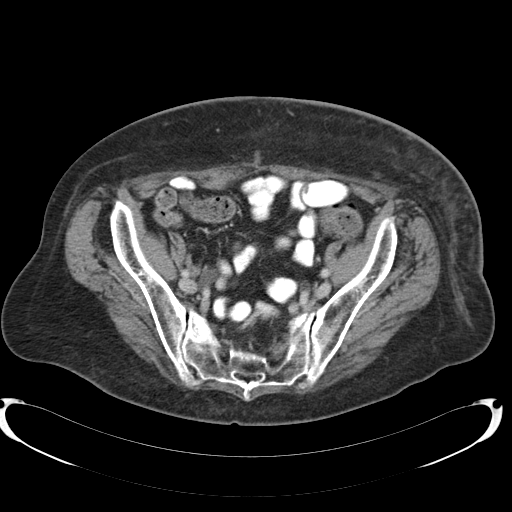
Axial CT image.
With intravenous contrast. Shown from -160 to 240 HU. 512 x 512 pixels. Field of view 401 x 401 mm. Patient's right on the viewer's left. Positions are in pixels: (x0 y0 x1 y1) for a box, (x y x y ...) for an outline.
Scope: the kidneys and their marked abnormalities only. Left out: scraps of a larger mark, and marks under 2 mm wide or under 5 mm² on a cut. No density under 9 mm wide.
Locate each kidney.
No kidney is on this slice, which lies roughly 8 cm below the level of the kidneys.
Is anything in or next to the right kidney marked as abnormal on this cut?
No.
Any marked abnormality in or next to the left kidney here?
No.